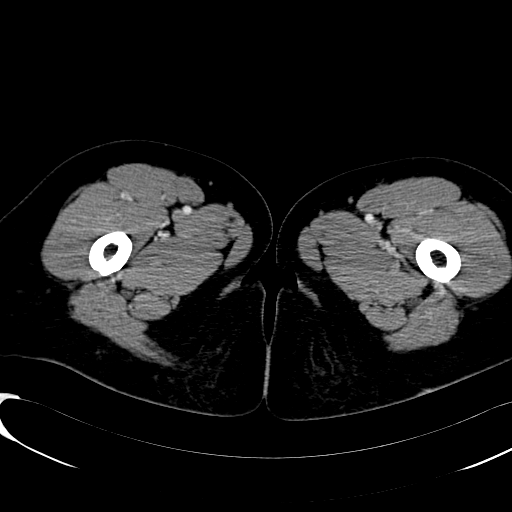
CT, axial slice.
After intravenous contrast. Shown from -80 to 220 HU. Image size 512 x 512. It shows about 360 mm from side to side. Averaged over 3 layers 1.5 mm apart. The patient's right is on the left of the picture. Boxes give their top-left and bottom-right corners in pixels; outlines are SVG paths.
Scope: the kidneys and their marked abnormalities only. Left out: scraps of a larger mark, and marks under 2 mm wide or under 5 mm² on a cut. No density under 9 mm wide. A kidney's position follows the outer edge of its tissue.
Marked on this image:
This slice is roughly 27 cm below the level of the kidneys and shows no kidney.